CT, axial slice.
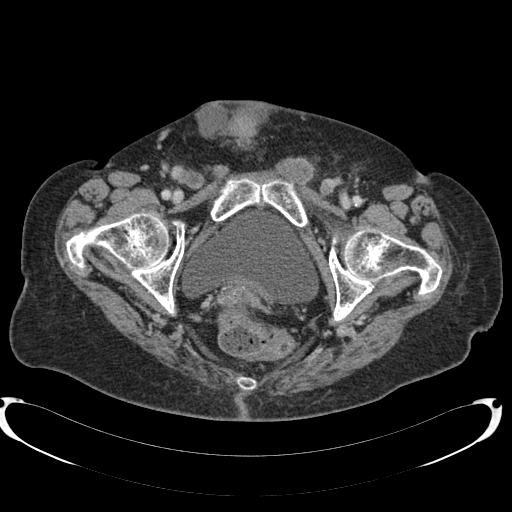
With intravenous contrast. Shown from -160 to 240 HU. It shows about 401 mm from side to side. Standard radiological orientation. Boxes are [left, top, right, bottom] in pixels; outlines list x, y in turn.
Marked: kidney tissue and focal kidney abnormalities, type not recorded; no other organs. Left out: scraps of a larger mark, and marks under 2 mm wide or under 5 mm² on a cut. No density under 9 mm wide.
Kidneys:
No kidney is on this slice, which lies about 15 cm below the level of the kidneys.